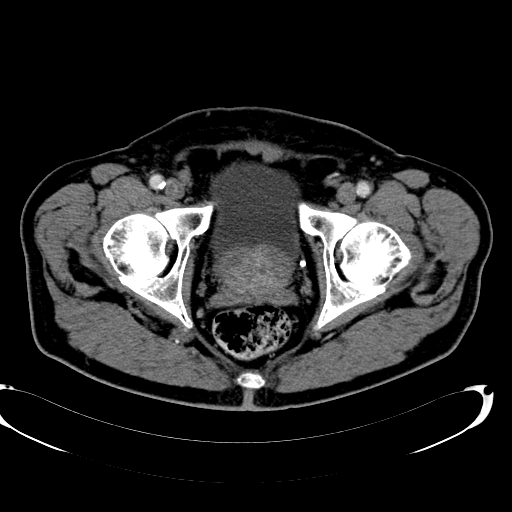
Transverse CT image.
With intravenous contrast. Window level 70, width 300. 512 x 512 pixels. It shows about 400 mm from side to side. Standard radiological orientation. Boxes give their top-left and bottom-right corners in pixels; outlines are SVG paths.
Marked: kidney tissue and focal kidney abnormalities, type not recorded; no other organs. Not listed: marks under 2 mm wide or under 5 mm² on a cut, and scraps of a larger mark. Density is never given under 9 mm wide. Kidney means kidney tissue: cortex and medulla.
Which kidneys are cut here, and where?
No kidney is on this slice, which lies about 17 cm below the level of the kidney.
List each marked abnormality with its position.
None.